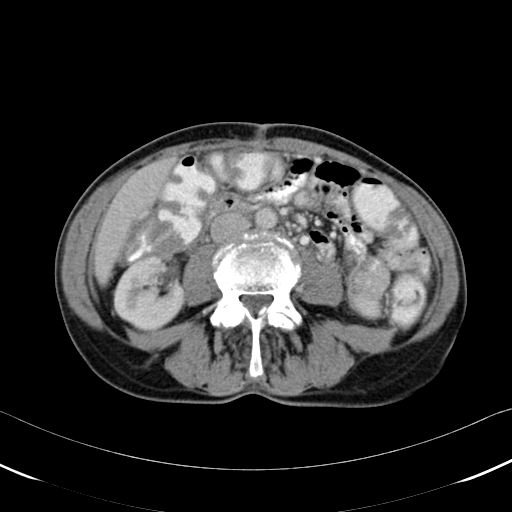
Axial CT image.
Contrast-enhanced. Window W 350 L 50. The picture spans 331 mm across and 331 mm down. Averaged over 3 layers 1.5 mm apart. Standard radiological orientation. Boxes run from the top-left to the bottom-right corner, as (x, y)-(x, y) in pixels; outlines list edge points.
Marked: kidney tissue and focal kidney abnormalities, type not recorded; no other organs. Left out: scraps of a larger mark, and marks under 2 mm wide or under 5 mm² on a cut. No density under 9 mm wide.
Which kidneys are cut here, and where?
Right kidney tissue: outline (149, 256) (156, 256) (166, 263) (167, 266) (166, 274) (160, 274) (158, 278) (158, 294) (165, 295) (169, 290) (169, 283) (175, 278) (178, 278) (179, 284) (183, 289) (184, 295) (183, 305) (179, 309) (178, 314) (169, 323) (158, 329) (139, 328) (138, 326) (133, 325) (132, 323) (122, 319) (118, 313) (114, 311) (114, 291) (116, 290) (116, 286) (118, 285) (122, 274) (127, 270) (128, 266) (130, 266) (137, 260). Left kidney tissue: outline (356, 298) (374, 301) (378, 303) (381, 307) (381, 313) (379, 317) (377, 317) (376, 319) (370, 319) (369, 317) (365, 317) (361, 315) (358, 312) (355, 305) (355, 299); the slice crosses its lower pole.
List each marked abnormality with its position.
- Right renal focal abnormality, at (142, 284)-(149, 291); under 5 mm on this cut.
No focal abnormality is marked in the left kidney on this image.